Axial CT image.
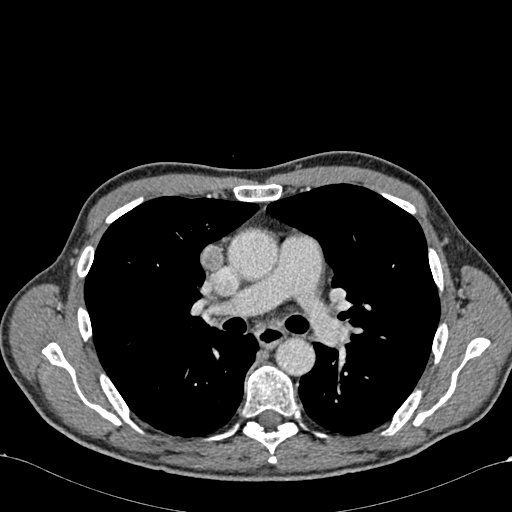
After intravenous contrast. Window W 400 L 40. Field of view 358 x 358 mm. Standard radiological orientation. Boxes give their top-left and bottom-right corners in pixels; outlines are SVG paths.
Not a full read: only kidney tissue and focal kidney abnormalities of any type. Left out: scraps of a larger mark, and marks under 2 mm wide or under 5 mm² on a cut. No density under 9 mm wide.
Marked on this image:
This slice is roughly 16 cm above the level of the kidney and shows no kidney.